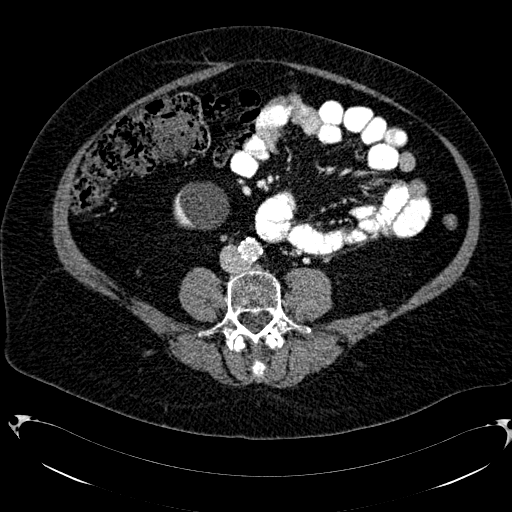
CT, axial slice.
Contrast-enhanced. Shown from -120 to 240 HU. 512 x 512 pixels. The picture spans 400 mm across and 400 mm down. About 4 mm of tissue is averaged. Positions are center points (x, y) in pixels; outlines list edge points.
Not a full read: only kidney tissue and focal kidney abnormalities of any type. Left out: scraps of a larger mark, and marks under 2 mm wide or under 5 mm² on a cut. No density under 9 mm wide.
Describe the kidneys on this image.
Right kidney tissue: outline (183, 188) (185, 189) (180, 198) (180, 207) (186, 218) (191, 223) (194, 224) (195, 227) (187, 227) (181, 224) (176, 217) (175, 210) (176, 209) (177, 198) (179, 193). The left kidney is not seen on this cut.
[{"finding": "focal lesion", "kidney": "right", "size": "38 x 33 mm", "density": "mean about 5 HU, close to water in density, darker than the nearby kidney tissue (about 120 HU)", "location": "outline (192, 184) (206, 184) (213, 186) (219, 189) (225, 195) (228, 203) (228, 210) (224, 219) (218, 225) (213, 227) (196, 226) (190, 223) (184, 216) (180, 208) (180, 197) (184, 190)"}]